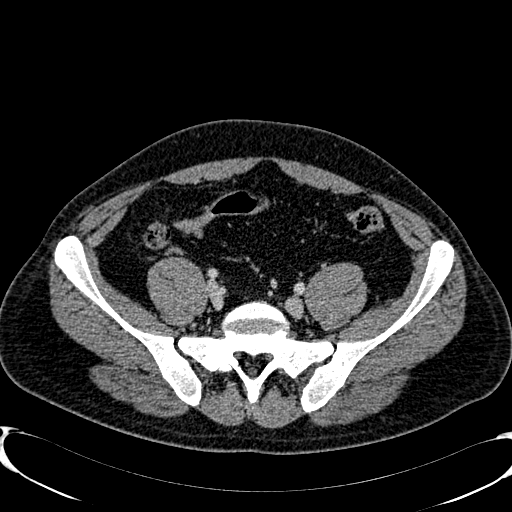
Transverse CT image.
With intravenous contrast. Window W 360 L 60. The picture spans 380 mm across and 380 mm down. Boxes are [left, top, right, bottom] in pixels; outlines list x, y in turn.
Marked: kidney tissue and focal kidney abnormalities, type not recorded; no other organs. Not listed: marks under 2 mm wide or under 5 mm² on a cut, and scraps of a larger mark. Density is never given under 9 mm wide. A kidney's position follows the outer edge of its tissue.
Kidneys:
No kidney is on this slice, which lies about 12 cm below the level of the kidneys.